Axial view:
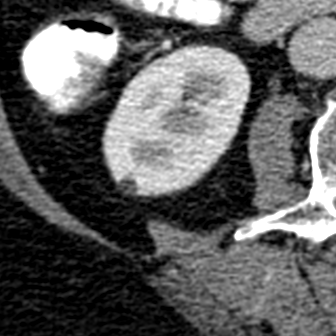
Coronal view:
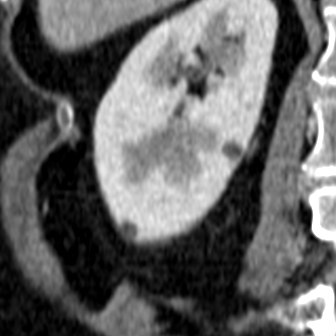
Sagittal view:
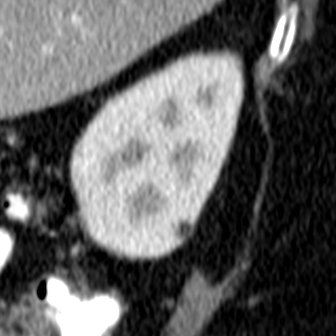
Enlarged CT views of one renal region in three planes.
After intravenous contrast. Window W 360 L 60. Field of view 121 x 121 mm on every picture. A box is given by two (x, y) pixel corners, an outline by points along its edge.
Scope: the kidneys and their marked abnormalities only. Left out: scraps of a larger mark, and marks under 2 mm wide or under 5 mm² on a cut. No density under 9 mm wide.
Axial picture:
Right kidney tissue: outline (193, 46) (221, 48) (232, 53) (233, 56) (243, 62) (245, 72) (249, 74) (249, 96) (245, 98) (241, 120) (237, 123) (234, 130) (234, 137) (228, 141) (228, 145) (224, 153) (218, 157) (217, 162) (210, 167) (196, 183) (192, 183) (186, 190) (181, 190) (172, 194) (145, 194) (143, 198) (136, 198) (135, 190) (137, 188) (137, 183) (135, 181) (135, 177) (133, 175) (126, 175) (120, 183) (116, 181) (116, 177) (110, 170) (107, 155) (103, 152) (103, 136) (107, 134) (108, 122) (112, 116) (112, 112) (116, 110) (120, 96) (124, 93) (129, 82) (131, 82) (137, 74) (142, 73) (148, 65) (152, 65) (155, 61) (168, 57) (171, 53) (182, 48) (191, 48); the slice crosses its lower pole.
9 x 8 mm focal abnormality of the right kidney, posterolateral part, at (114, 173)-(139, 200).
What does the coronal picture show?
Right kidney tissue: outline (202, 0) (268, 0) (276, 13) (277, 35) (272, 47) (268, 71) (268, 82) (260, 103) (257, 123) (253, 130) (252, 139) (245, 148) (241, 148) (235, 141) (227, 143) (223, 148) (222, 151) (224, 155) (234, 162) (233, 172) (227, 179) (224, 190) (215, 204) (207, 210) (205, 215) (196, 224) (186, 232) (177, 233) (172, 237) (167, 237) (162, 240) (136, 240) (137, 226) (129, 220) (119, 222) (111, 213) (107, 199) (102, 192) (99, 171) (95, 164) (95, 117) (99, 113) (102, 99) (115, 81) (120, 72) (120, 68) (129, 54) (135, 50) (136, 46) (155, 28) (158, 28) (165, 20) (171, 19) (179, 12) (186, 11).
Focal abnormality of the right kidney, lateral lower pole, 8 x 7 mm, at (116, 218)-(139, 245). The right kidney has a focal abnormality of 8 x 7 mm, medial mid portion, at (220, 139)-(246, 163).
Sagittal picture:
Right kidney tissue: outline (209, 54) (229, 54) (238, 59) (242, 67) (244, 86) (243, 98) (238, 109) (236, 123) (228, 145) (227, 155) (219, 169) (217, 181) (209, 193) (200, 213) (193, 222) (187, 220) (180, 220) (178, 222) (175, 231) (181, 238) (172, 250) (162, 256) (130, 258) (103, 247) (87, 232) (82, 220) (81, 209) (78, 204) (78, 197) (73, 181) (73, 158) (79, 141) (95, 116) (100, 113) (101, 109) (110, 100) (128, 90) (135, 84) (143, 81) (151, 75) (161, 72) (165, 67) (172, 65) (183, 58) (198, 55) (205, 56).
Focal abnormality of the right kidney, posterior lower pole, 9 x 8 mm, at (173, 217)-(199, 245).
The focal abnormality at (114, 173)-(139, 200) (axial), (116, 218)-(139, 245) (coronal) and (173, 217)-(199, 245) (sagittal) is one and the same: right kidney, posterolateral lower pole, 8 x 8 x 9 mm (transverse x AP x craniocaudal).